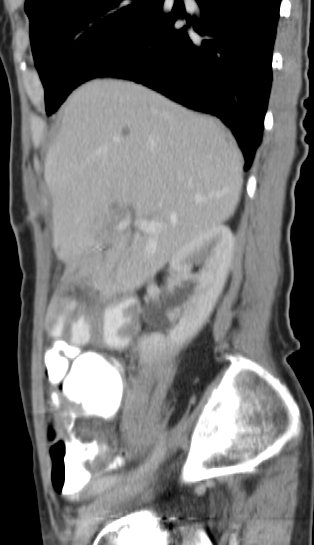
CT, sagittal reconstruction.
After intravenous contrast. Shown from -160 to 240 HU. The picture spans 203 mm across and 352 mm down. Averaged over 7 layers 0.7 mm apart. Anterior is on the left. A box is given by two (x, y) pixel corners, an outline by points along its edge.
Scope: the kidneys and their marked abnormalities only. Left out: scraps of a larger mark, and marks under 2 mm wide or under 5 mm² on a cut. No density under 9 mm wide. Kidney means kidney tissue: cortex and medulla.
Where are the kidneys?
Right kidney tissue: outline (221, 224) (227, 225) (234, 235) (235, 249) (232, 257) (233, 265) (228, 273) (222, 294) (218, 299) (208, 322) (180, 350) (172, 355) (167, 355) (164, 359) (162, 359) (156, 364) (150, 364) (143, 359) (140, 359) (136, 352) (136, 346) (141, 336) (151, 332) (165, 332) (177, 320) (177, 314) (182, 309) (183, 305) (188, 300) (194, 290) (195, 285) (191, 281) (183, 281) (181, 279) (174, 278) (171, 275) (171, 254) (182, 244) (202, 230) (205, 230) (212, 225).
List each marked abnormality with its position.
The right kidney shows no marked focal lesion here.